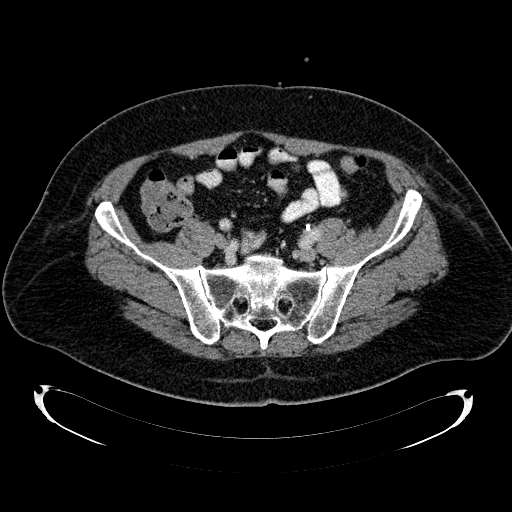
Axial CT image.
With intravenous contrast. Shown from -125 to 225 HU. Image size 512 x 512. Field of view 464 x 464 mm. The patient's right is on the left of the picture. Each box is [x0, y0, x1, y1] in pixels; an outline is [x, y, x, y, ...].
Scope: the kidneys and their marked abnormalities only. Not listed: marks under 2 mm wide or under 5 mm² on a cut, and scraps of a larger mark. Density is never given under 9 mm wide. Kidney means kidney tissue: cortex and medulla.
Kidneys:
The slice lies below the level of the kidneys, by roughly 10 cm; no kidney tissue is cut.